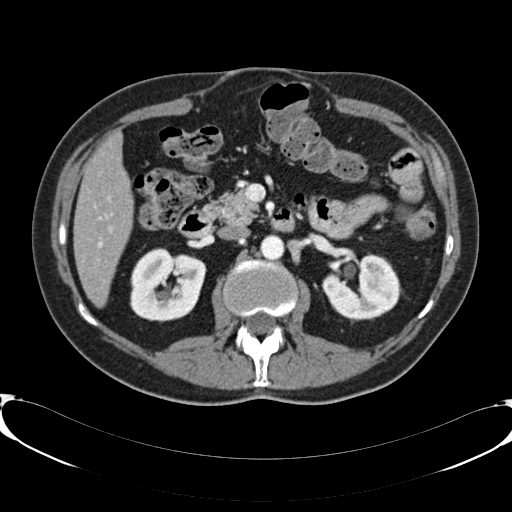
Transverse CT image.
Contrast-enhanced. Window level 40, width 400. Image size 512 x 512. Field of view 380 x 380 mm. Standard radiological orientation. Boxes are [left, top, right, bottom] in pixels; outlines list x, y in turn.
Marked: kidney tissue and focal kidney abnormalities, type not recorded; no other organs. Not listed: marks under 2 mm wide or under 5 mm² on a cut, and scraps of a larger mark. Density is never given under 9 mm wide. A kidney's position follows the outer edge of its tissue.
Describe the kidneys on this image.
The right renal parenchyma is at [129, 247, 208, 323]. The left renal parenchyma is at [321, 253, 402, 321]; the slice crosses its middle third.
No focal abnormality is marked in either kidney on this image.